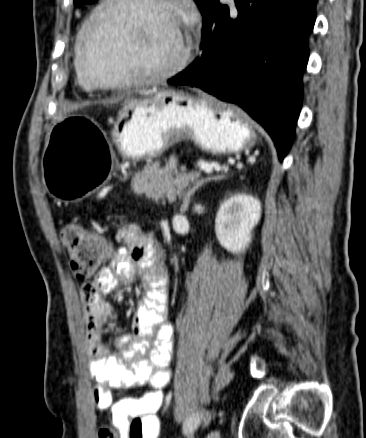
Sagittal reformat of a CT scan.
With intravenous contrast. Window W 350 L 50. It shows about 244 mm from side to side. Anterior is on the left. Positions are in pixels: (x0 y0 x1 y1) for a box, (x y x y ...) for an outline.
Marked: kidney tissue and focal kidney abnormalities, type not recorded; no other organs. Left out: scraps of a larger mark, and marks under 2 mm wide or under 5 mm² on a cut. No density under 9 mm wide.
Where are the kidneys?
The left renal parenchyma is at (214 189 263 254).
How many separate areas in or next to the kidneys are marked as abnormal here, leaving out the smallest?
None.
No abnormality is recorded in the left kidney on this cut.